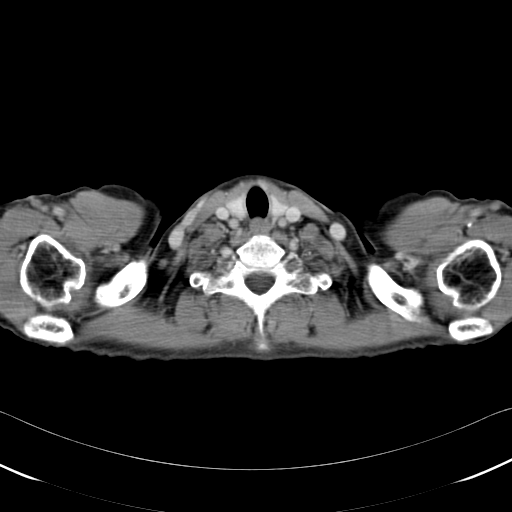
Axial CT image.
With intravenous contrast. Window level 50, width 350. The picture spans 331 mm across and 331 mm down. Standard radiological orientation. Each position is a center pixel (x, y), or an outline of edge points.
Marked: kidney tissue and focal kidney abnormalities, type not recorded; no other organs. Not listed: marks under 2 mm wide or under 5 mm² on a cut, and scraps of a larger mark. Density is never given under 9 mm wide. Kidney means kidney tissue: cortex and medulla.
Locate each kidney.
This slice is about 26 cm above the level of the kidneys and shows no kidney.
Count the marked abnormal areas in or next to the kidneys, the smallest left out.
None.